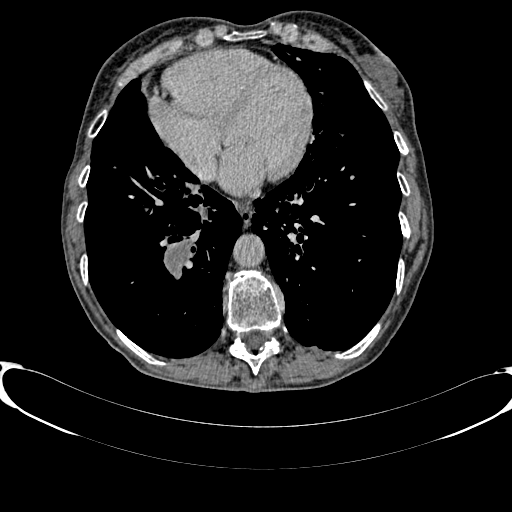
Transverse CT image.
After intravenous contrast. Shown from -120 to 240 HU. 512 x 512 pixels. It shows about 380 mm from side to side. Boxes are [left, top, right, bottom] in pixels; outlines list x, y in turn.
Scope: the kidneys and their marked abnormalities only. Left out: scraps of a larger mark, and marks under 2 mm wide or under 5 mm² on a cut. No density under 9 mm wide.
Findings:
No kidney is on this slice, which lies roughly 4 cm above the level of the kidneys.